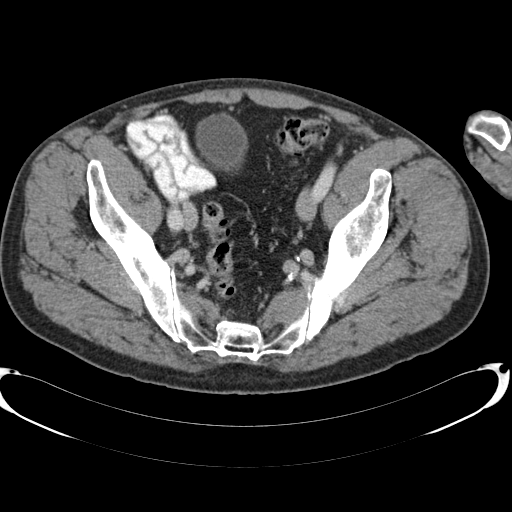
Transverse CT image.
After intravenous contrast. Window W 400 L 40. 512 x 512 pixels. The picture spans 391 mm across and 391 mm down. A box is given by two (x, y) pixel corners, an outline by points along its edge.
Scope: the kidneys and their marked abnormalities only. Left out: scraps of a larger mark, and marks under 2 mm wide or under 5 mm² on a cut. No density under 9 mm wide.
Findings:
The slice lies below the level of the kidneys, by roughly 12 cm; no kidney tissue is cut.